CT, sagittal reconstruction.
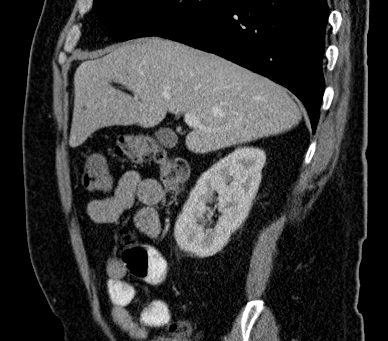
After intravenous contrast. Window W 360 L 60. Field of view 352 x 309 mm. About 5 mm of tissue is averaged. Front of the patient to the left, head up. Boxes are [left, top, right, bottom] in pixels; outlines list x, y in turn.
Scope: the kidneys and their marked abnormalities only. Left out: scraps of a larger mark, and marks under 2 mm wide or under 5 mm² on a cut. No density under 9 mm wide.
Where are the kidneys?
Right kidney tissue: [172, 145, 268, 259].
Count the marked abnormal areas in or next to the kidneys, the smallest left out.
None.
No focal abnormality is marked in the right kidney on this image.